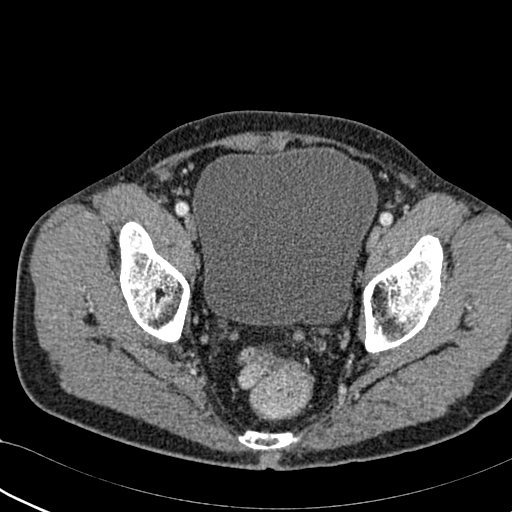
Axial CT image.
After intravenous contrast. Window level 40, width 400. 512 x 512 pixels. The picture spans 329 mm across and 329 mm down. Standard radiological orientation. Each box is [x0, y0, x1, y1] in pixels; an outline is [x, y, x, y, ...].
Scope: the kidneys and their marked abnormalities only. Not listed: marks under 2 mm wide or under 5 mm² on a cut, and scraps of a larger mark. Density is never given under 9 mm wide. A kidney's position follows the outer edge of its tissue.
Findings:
The slice lies below the level of the kidney, by about 15 cm; no kidney tissue is cut.